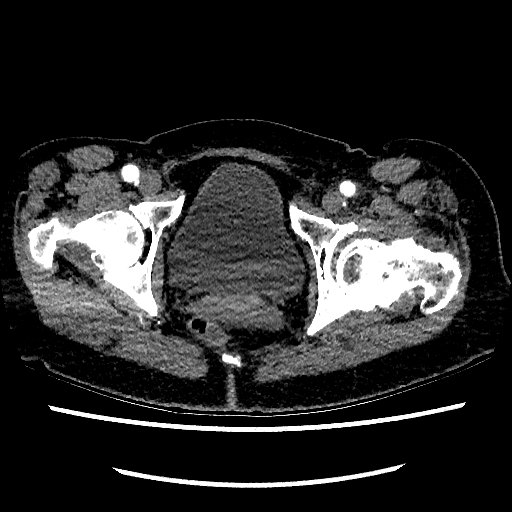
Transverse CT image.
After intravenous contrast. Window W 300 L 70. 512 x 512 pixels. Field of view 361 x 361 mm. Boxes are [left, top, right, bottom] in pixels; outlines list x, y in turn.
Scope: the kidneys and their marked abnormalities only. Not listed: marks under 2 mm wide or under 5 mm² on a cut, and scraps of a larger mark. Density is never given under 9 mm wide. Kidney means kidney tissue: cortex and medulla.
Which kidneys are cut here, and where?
This slice is about 14 cm below the level of the kidneys and shows no kidney.
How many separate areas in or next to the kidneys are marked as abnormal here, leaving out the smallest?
None.